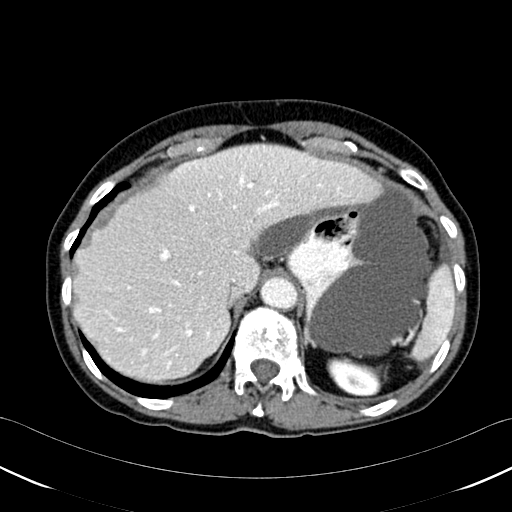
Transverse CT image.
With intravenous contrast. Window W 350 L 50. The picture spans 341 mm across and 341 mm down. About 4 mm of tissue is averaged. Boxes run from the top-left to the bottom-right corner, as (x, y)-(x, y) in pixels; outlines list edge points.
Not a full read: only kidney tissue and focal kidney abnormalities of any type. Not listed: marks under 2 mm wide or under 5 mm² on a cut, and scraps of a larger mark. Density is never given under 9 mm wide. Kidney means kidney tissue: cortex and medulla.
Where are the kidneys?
The right kidney is not seen on this cut. The left renal parenchyma is at (328, 358)-(380, 397); the slice crosses its upper pole.
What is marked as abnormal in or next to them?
The left kidney shows no marked abnormality here.